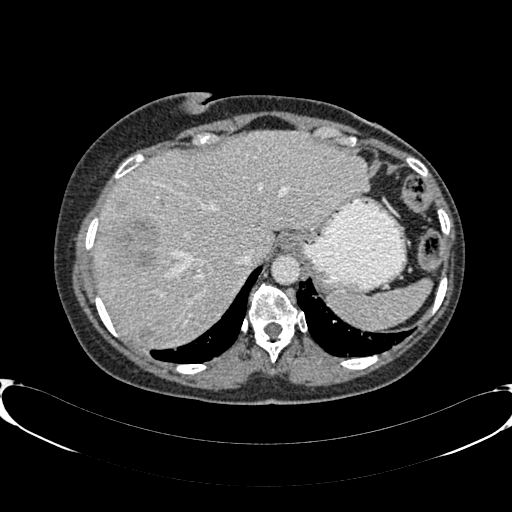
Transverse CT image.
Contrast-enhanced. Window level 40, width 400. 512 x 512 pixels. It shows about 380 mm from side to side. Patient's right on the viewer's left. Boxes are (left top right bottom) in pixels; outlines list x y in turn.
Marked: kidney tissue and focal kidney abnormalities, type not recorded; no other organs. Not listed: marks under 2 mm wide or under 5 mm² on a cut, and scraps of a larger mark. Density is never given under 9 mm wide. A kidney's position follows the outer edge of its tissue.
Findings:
This slice is less than 3 cm above the level of the kidneys and shows no kidney.